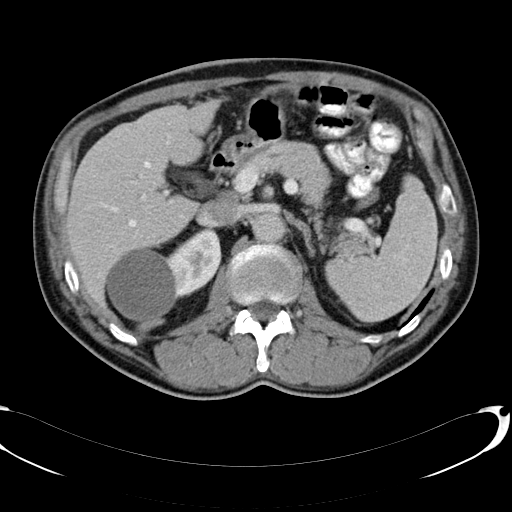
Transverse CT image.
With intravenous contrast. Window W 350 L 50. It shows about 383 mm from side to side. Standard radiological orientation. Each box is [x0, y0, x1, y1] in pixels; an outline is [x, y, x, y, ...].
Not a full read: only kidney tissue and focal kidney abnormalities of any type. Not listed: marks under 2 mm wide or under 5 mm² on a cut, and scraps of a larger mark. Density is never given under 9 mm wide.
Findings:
Right kidney tissue: outline [206, 230, 213, 231, 218, 238, 219, 248, 221, 249, 221, 262, 219, 263, 218, 269, 210, 281, 207, 282, 205, 285, 199, 287, 194, 291, 191, 291, 190, 293, 183, 294, 180, 298, 176, 299, 177, 297, 175, 293, 175, 280, 166, 258, 174, 254, 179, 249, 180, 246, 189, 241, 195, 235]; the slice crosses its upper pole. The left kidney is not seen on this cut.
The right kidney has an abnormality of 55 by 54 mm, lateral part, outline [145, 247, 152, 249, 159, 255, 166, 258, 175, 279, 175, 292, 177, 297, 170, 309, 158, 317, 151, 319, 131, 319, 122, 314, 114, 306, 109, 293, 105, 287, 106, 277, 111, 268, 123, 255, 132, 250, 141, 249]; attenuation near 30 HU, darker than the nearby kidney tissue (about 130 HU).